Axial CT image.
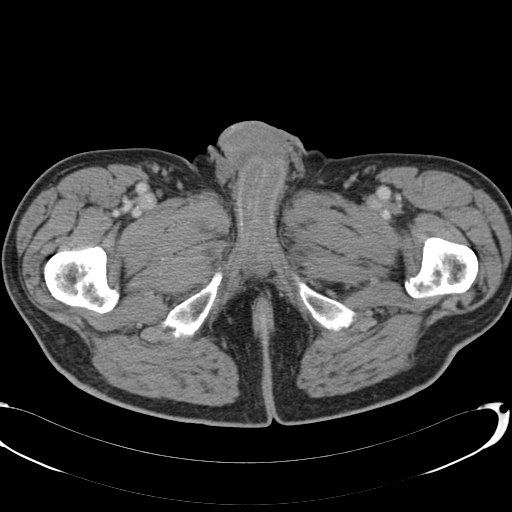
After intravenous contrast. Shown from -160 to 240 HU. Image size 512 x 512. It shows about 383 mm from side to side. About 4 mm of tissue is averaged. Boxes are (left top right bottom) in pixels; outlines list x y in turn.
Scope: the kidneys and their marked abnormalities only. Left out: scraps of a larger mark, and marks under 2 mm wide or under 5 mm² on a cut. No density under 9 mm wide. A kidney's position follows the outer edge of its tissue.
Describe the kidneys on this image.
This slice is roughly 17 cm below the level of the kidneys and shows no kidney.